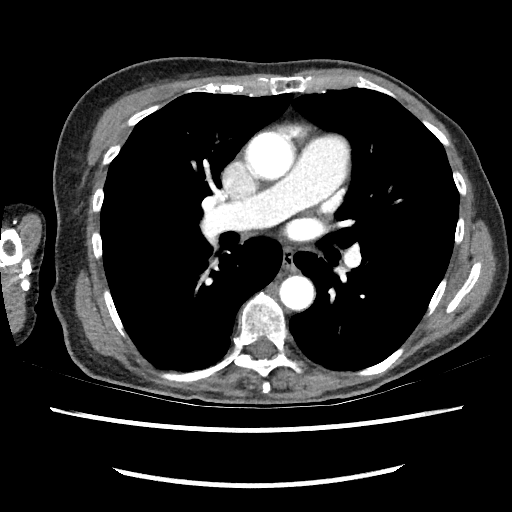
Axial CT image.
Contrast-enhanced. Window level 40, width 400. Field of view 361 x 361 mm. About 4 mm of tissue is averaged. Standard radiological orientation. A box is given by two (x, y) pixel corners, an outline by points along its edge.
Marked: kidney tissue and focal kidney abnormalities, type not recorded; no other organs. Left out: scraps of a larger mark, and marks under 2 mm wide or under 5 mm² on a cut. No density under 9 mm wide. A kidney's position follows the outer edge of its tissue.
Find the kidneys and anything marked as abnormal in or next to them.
The slice lies above the level of the kidneys, by about 10 cm; no kidney tissue is cut.